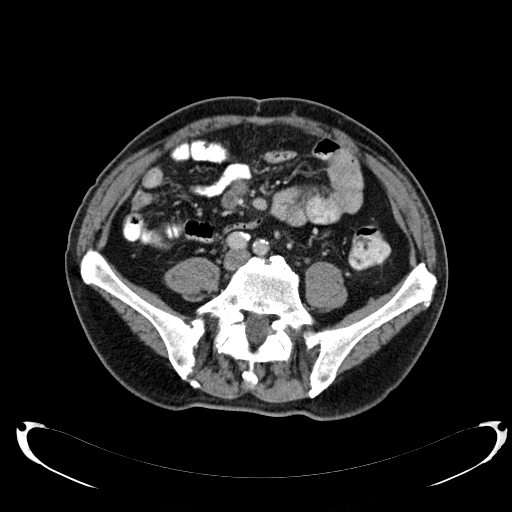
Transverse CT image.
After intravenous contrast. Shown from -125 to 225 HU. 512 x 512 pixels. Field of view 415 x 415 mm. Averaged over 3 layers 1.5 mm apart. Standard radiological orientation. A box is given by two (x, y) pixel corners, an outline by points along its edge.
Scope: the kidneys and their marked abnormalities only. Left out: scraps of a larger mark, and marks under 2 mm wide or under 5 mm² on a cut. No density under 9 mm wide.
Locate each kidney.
The slice lies below the level of the kidneys, by roughly 3 cm; no kidney tissue is cut.
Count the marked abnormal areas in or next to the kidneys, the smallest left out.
None.